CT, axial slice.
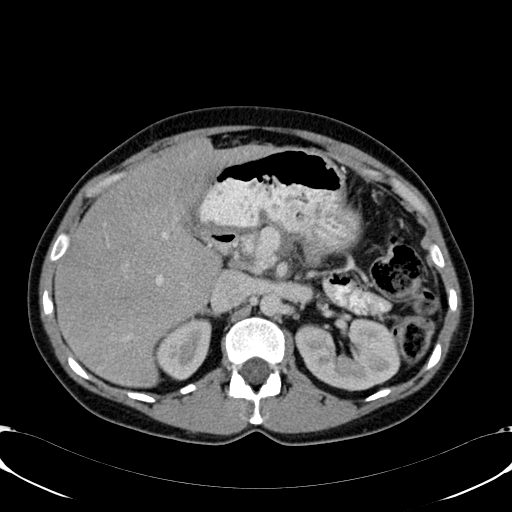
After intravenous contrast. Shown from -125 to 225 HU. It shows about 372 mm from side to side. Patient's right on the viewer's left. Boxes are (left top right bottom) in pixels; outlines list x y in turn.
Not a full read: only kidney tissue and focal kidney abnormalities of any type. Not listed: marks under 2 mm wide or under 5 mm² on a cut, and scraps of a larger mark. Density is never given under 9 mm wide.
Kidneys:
Right kidney tissue: (154 318 213 382), cut through its upper third. Left kidney tissue: (294 317 402 393), at the level of its middle third.
No focal abnormality is recorded in either kidney on this cut.